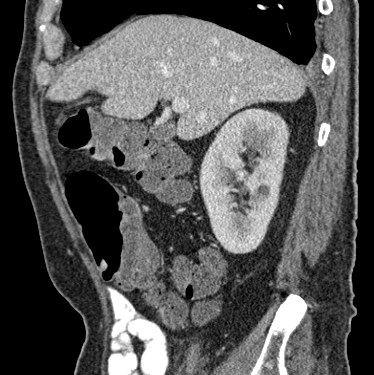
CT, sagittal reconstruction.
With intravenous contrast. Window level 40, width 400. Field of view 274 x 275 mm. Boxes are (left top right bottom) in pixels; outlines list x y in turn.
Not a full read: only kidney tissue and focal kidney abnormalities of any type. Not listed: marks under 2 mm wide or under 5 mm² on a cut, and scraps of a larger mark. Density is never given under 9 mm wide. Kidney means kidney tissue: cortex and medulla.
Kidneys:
Right kidney tissue: (198 106 290 256).
Focal abnormality of the right kidney, posterior middle third, 1.0 x 0.9 cm, at (255 183 271 198); attenuation near 15 HU, near water density, darker than the nearby kidney tissue (about 130 HU).